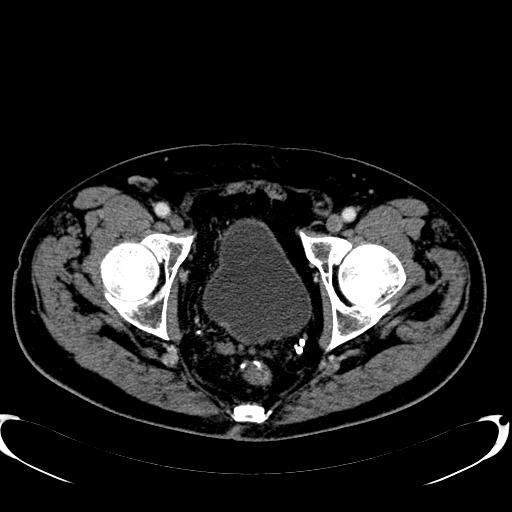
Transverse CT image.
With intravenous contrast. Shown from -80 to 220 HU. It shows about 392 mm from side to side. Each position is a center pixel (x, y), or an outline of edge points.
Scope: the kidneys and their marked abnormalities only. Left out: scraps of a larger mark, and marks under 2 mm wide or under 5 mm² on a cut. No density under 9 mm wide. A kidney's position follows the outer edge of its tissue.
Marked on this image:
No kidney is on this slice, which lies about 14 cm below the level of the kidneys.